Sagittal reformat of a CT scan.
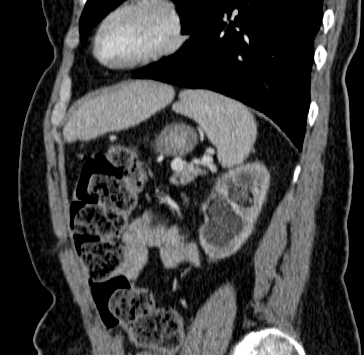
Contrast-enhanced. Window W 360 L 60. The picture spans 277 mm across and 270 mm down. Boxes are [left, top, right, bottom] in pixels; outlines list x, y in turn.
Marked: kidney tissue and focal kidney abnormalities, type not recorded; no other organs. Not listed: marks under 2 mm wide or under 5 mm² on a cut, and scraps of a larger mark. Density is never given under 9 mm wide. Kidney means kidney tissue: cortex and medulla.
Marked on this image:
Left kidney tissue: outline [251, 162, 257, 162, 261, 164, 268, 170, 270, 174, 270, 184, 263, 205, 259, 212, 255, 227, 252, 230, 249, 237, 236, 253, 221, 261, 211, 261, 201, 247, 201, 242, 199, 239, 199, 234, 201, 231, 200, 228, 205, 225, 206, 237, 220, 247, 224, 247, 229, 242, 231, 237, 240, 229, 241, 226, 241, 222, 237, 219, 236, 214, 232, 211, 231, 206, 227, 203, 228, 200, 233, 199, 237, 204, 237, 207, 249, 207, 252, 204, 251, 202, 253, 200, 252, 183, 249, 182, 245, 176, 240, 176, 235, 182, 227, 183, 229, 186, 229, 191, 233, 192, 230, 197, 225, 197, 216, 193, 215, 186, 219, 178, 225, 172, 233, 168, 242, 166, 244, 164, 249, 164].
No focal abnormality is recorded in the left kidney on this cut.